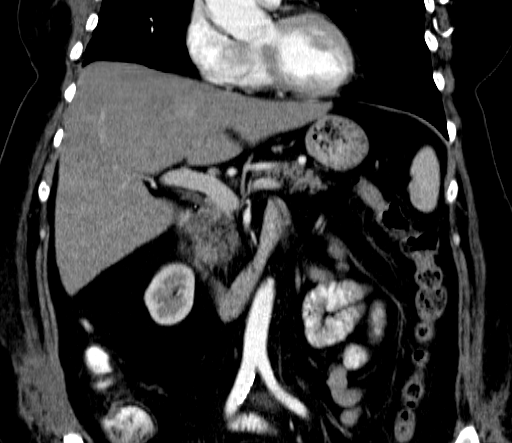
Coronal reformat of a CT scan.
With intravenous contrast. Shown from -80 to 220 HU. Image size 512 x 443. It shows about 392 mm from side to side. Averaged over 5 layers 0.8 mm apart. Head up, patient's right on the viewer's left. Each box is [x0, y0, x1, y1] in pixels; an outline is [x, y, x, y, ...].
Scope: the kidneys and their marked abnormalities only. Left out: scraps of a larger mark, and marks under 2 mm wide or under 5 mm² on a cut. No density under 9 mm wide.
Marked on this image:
The right renal parenchyma is at [143, 261, 197, 328]. No left kidney on this image.
No focal lesion is recorded in the right kidney on this cut.